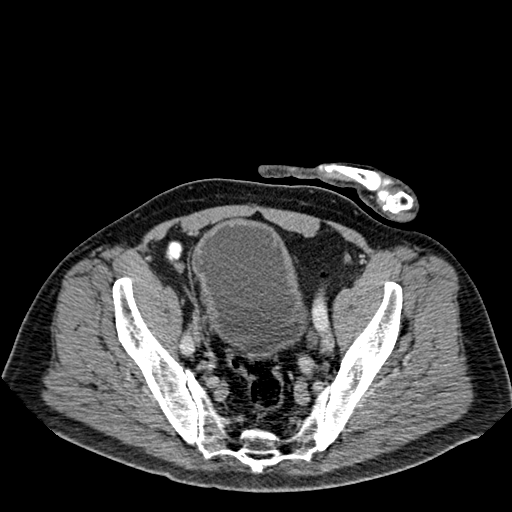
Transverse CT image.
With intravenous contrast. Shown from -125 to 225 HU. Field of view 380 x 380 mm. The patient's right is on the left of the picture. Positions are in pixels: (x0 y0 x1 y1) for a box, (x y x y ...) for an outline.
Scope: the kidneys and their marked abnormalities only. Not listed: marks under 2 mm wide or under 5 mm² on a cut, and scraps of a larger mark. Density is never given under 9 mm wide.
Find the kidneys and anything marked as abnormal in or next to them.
This slice is roughly 10 cm below the level of the kidney and shows no kidney.